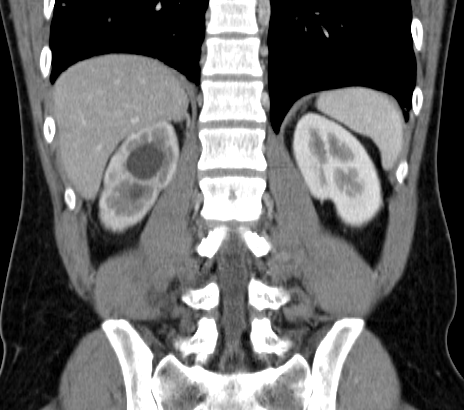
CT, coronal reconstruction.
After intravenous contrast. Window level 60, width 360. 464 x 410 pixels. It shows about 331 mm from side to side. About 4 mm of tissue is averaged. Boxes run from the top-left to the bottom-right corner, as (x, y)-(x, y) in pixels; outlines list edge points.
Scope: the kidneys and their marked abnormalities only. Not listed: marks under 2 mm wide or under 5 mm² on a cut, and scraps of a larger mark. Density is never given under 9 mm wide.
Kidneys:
Right kidney tissue: (97, 118)-(181, 232). Left kidney (291, 110)-(383, 227).
No focal lesion is recorded in either kidney on this cut.